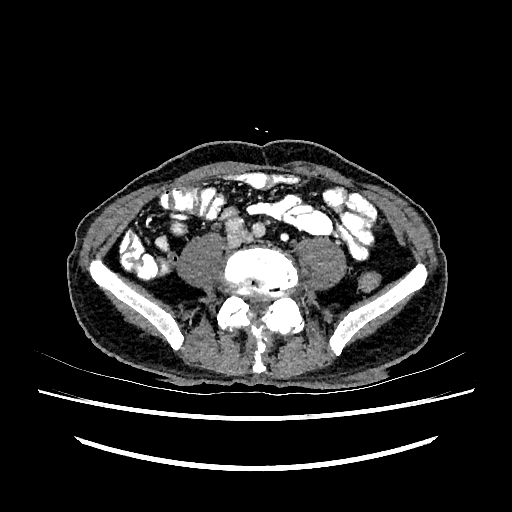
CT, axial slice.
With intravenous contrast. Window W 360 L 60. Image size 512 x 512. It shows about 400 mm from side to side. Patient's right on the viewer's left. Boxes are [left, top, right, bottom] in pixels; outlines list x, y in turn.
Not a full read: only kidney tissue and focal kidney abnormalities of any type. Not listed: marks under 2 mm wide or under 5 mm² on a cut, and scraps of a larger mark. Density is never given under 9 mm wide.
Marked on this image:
No kidney is on this slice, which lies about 3 cm below the level of the kidneys.